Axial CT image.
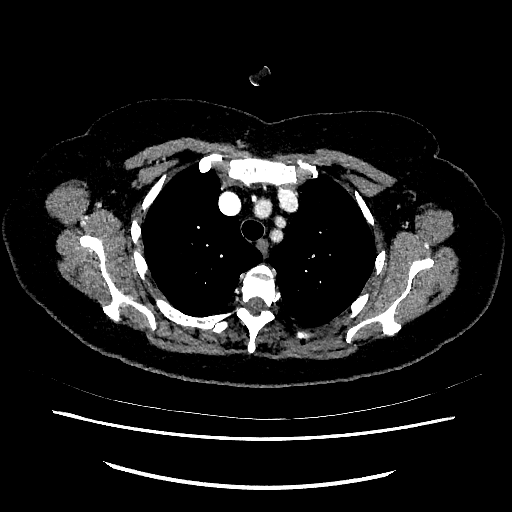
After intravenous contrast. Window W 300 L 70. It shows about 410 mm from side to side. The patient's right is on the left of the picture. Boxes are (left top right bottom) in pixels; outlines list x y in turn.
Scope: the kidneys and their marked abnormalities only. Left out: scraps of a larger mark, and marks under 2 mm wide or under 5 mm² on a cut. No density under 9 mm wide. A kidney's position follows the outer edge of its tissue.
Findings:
This slice is roughly 20 cm above the level of the kidneys and shows no kidney.